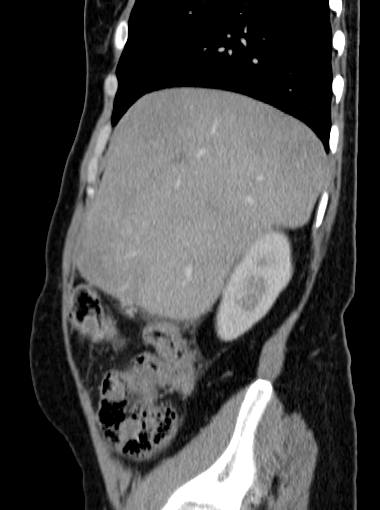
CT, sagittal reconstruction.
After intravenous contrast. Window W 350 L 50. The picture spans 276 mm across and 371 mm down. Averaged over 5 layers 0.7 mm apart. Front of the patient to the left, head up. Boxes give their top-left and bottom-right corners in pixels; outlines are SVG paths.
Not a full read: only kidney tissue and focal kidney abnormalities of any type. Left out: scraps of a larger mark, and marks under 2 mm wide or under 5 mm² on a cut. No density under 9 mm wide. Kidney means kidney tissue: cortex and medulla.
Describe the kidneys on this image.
Right kidney tissue: outline M269 231H279L288 240L290 245V258L293 261V274L284 289L275 300L270 310L260 322L243 336L234 341L224 342L218 337L215 324L217 310L220 306L221 291L231 273L236 267L237 261L243 256L247 248L266 232Z.
The right kidney shows no marked lesion here.